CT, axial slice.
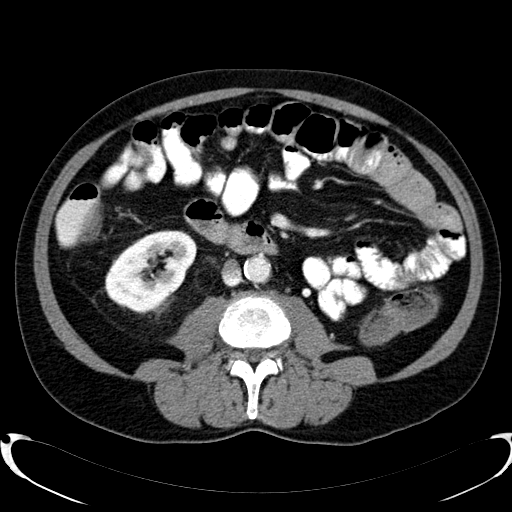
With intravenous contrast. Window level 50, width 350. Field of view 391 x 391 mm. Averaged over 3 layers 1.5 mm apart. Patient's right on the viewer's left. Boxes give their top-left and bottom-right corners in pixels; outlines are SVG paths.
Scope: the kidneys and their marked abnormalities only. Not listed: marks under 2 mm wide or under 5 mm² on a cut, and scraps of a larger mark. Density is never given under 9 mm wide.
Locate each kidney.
The right renal parenchyma is at x1=104 y1=229 x2=199 y2=315. The left kidney is absent.
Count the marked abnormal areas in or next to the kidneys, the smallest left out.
None to list on this cut.